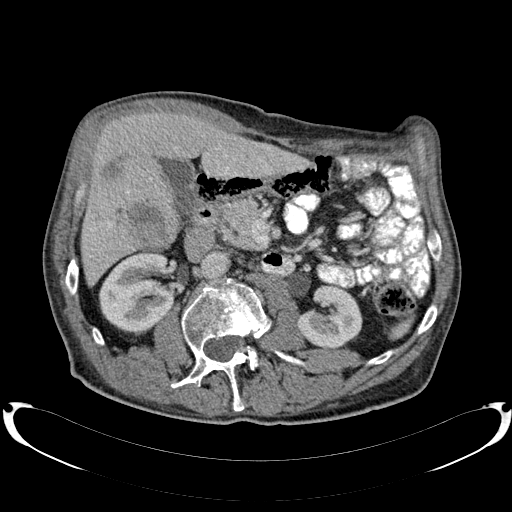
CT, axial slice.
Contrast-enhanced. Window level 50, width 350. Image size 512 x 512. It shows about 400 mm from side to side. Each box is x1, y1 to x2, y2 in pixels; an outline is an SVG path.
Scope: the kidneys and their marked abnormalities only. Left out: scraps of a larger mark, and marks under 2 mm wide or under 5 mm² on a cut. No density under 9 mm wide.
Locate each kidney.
Right kidney tissue: outline M141 253H152L153 255H161L166 257V259L168 261L166 262L164 270L152 273L148 275L146 278L155 280L161 285H165L169 291H173L174 303L173 306L170 308L168 314L162 317L150 329L144 330L140 333H133L118 328L106 319L104 313L101 310L100 291L102 284L104 283L106 278L120 262L126 260L128 257L140 255Z, at the level of its mid portion. Left kidney tissue: outline M323 285H334L335 287H338L348 292L355 298L358 307L360 308L362 319L360 333L355 338L349 340L347 343L340 347L329 348L316 346L309 339H307L305 335L302 333V331L298 328V321L300 316L307 311L315 310L318 314L325 317H329L337 313V311L334 307H323L314 301V294L316 289L322 287Z.
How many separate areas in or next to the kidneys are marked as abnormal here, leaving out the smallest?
None.
No lesion is recorded in either kidney on this cut.